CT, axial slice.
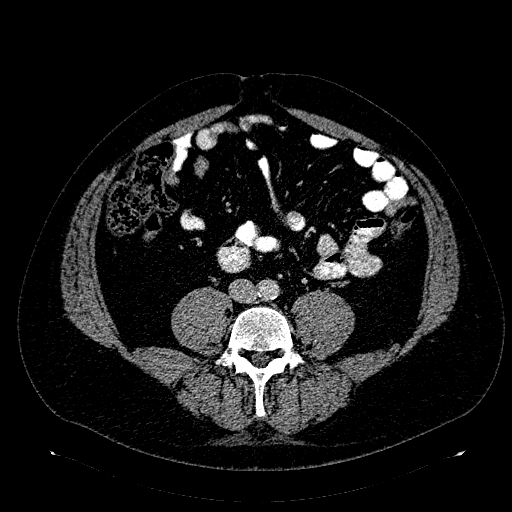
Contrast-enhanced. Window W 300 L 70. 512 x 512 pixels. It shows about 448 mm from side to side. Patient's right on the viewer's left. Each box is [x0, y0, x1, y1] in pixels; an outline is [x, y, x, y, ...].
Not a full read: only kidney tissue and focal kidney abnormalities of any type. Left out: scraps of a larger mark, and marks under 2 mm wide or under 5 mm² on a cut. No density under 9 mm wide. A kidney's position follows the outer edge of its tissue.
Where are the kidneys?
The slice lies below the level of the kidneys, by roughly 3 cm; no kidney tissue is cut.
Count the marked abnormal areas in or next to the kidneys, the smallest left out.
None.